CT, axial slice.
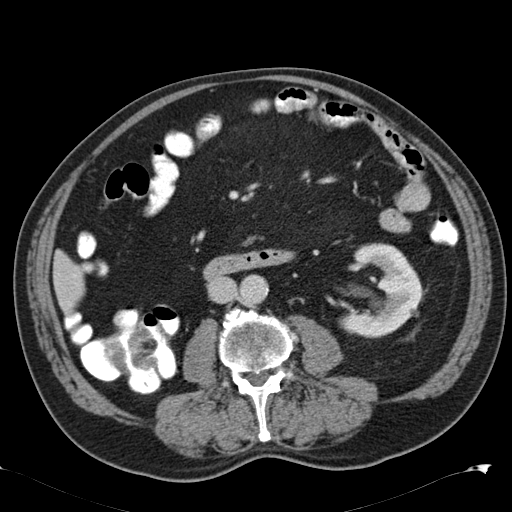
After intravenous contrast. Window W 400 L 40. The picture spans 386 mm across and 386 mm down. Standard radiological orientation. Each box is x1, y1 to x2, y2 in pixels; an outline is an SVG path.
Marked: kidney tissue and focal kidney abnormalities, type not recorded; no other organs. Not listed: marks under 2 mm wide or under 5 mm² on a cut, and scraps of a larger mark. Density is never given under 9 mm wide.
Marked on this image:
There is no right kidney. Left kidney x1=339 y1=242 x2=424 y2=339, at the level of its middle third.
- 1.0 x 0.6 cm focal lesion of the left kidney, posterolateral part, at x1=407 y1=307 x2=421 y2=319.